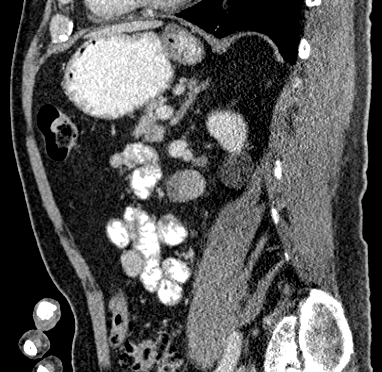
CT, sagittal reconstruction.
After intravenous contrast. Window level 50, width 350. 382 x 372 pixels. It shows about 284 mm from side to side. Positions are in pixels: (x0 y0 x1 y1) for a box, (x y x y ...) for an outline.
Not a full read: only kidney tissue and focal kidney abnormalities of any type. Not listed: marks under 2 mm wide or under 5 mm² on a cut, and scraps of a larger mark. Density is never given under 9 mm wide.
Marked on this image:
Left kidney (205 111 250 159).
28 x 25 mm lesion of the left kidney, outline (233 153 244 153 252 159 254 164 254 171 250 182 241 188 226 186 222 183 218 175 218 171 222 165 223 160); attenuation near -20 HU, darker than the nearby kidney tissue (about 110 HU).